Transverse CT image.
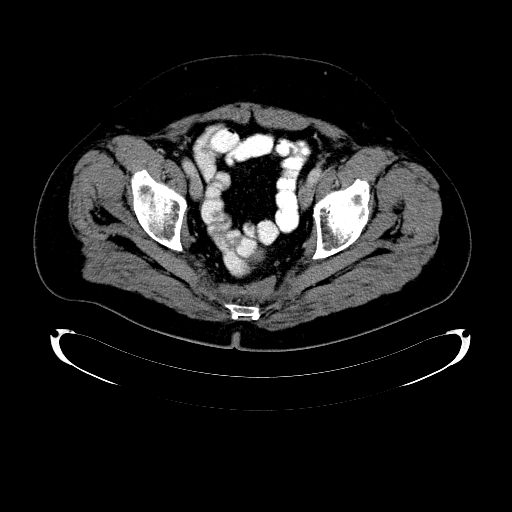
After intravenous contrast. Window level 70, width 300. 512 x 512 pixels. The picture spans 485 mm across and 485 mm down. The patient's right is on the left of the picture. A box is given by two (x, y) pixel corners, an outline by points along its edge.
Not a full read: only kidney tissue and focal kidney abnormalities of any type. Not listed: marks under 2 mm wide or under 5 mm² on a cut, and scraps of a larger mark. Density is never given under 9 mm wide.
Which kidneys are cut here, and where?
The slice lies below the level of the kidneys, by about 13 cm; no kidney tissue is cut.
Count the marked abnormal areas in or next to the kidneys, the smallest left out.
None.